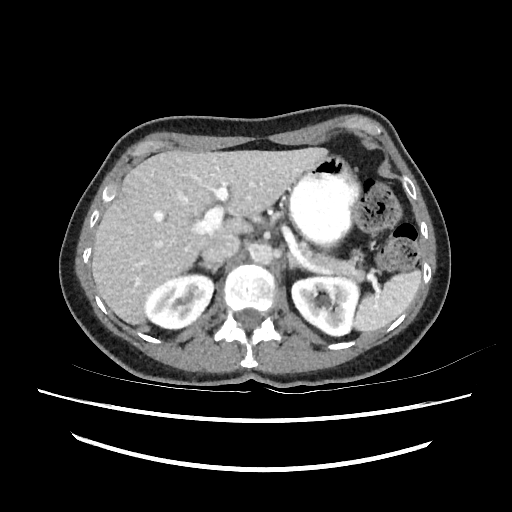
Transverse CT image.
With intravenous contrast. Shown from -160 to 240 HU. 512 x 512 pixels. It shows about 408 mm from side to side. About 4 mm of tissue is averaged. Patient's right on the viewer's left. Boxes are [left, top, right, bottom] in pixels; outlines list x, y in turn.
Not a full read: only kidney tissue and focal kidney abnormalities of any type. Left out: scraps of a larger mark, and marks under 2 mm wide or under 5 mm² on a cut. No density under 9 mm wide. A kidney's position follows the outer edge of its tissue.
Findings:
Right kidney tissue: outline [187, 274, 202, 275, 212, 280, 214, 285, 214, 292, 210, 304, 205, 309, 201, 317, 194, 323, 180, 329, 161, 328, 148, 317, 145, 310, 145, 303, 152, 292, 159, 285, 166, 281], at the level of its upper pole. Left kidney tissue: outline [315, 276, 324, 278, 349, 278, 358, 287, 358, 301, 351, 321, 352, 327, 351, 330, 342, 337, 329, 336, 324, 331, 312, 325, 304, 316, 303, 317, 299, 313, 298, 309, 293, 302, 291, 288, 297, 282].
No focal abnormality is recorded in either kidney on this cut.